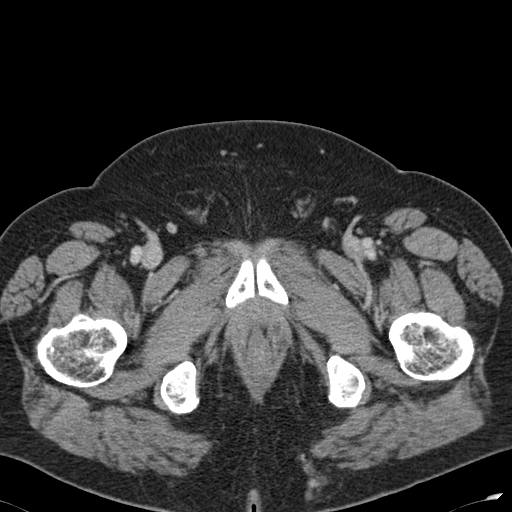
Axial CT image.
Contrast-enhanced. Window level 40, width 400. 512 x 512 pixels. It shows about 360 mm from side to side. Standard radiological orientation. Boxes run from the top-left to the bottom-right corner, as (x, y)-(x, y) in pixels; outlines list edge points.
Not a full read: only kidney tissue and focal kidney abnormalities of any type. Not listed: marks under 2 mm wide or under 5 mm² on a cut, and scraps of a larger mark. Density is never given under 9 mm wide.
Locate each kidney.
No kidney is on this slice, which lies roughly 23 cm below the level of the kidneys.
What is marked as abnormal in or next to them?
None.